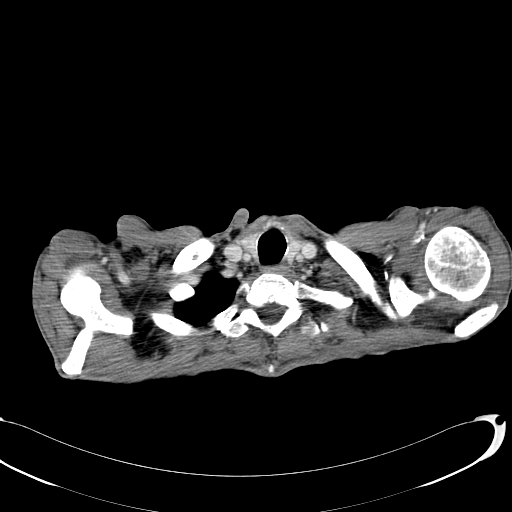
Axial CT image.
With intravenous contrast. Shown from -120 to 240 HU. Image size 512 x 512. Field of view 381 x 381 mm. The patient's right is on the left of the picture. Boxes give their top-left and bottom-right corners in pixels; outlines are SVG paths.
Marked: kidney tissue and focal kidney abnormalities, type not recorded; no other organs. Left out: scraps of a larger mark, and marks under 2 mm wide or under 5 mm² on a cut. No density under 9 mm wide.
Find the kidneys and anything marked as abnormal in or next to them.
The slice lies above the level of the kidney, by roughly 32 cm; no kidney tissue is cut.